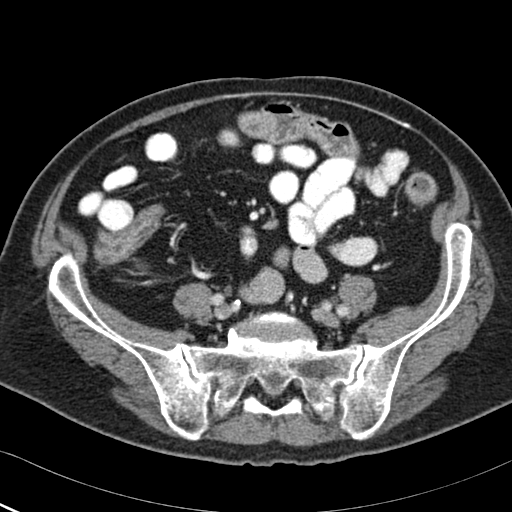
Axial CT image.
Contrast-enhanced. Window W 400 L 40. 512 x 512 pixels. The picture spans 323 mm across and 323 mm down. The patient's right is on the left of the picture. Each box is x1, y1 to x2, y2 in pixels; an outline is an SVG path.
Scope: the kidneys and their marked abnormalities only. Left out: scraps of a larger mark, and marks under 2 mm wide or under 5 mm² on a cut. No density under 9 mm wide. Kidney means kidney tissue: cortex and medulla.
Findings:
No kidney is on this slice, which lies about 6 cm below the level of the kidneys.